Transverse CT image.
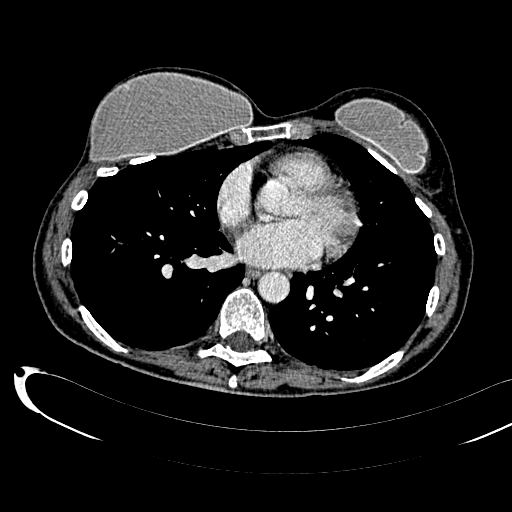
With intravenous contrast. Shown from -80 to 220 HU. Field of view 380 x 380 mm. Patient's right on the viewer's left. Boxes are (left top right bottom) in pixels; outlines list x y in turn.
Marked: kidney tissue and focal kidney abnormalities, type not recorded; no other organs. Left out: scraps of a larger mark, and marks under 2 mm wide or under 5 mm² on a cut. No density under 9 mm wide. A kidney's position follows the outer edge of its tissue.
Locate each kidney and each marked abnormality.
The slice lies above the level of the kidneys, by roughly 8 cm; no kidney tissue is cut.